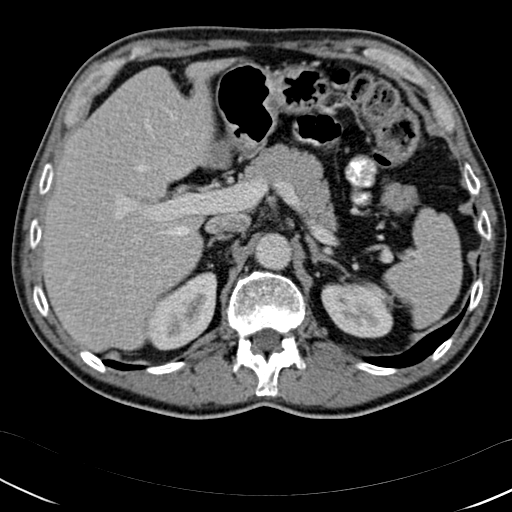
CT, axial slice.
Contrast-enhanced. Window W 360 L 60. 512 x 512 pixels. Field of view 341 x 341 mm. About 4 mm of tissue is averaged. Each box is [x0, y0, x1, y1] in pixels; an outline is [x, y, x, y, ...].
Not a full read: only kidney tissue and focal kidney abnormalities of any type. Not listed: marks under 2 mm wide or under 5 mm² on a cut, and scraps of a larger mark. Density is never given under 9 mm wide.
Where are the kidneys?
Right kidney tissue: [145, 271, 219, 352]; the slice crosses its upper pole. Left kidney [319, 282, 395, 340]; the slice crosses its upper pole.
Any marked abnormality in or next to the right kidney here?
No. No focal abnormality is marked in the right kidney on this image.
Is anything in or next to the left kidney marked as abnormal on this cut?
None to list on this cut.